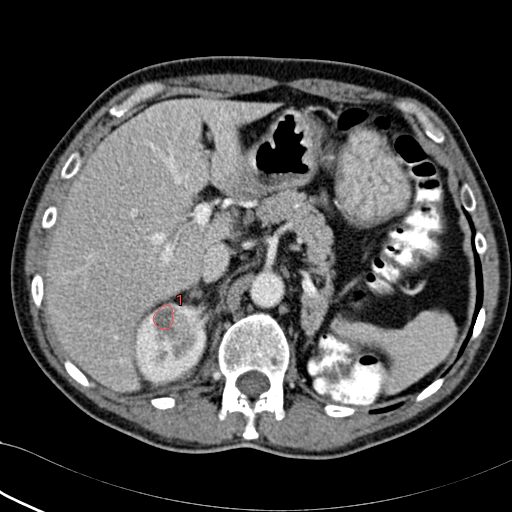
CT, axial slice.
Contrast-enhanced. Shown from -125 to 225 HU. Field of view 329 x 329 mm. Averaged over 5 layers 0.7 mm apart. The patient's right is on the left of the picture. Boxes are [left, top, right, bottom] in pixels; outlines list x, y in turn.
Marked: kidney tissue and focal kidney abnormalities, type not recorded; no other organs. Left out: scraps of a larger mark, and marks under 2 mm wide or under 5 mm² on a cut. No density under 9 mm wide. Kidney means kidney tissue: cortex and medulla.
Right kidney tissue: outline [164, 304, 178, 304, 182, 306, 195, 308, 201, 321, 201, 327, 203, 327, 204, 330, 206, 345, 204, 348, 204, 345, 203, 345, 203, 353, 201, 358, 190, 372, 188, 372, 178, 379, 157, 381, 148, 379, 139, 366, 139, 360, 137, 360, 137, 338, 139, 338, 139, 329, 141, 323, 143, 321, 146, 321, 153, 312, 157, 312, 155, 317, 155, 321, 159, 326, 166, 328, 170, 325, 172, 313, 170, 308, 164, 308]; the slice crosses its upper pole. No left kidney on this image.
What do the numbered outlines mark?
1. 14 x 11 mm focal lesion of the right kidney, anterior part, about 40 HU inside, lower than the kidney tissue beside it (about 105 HU).